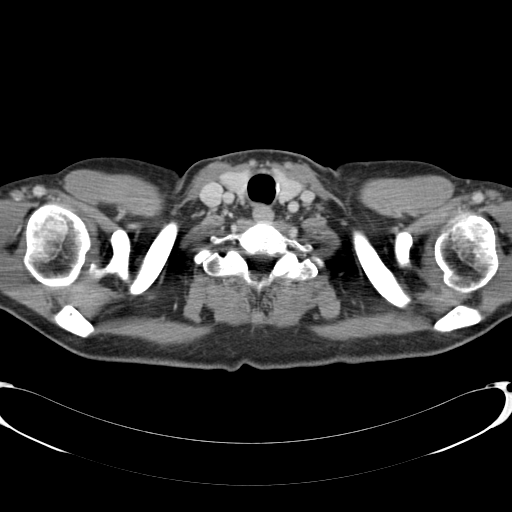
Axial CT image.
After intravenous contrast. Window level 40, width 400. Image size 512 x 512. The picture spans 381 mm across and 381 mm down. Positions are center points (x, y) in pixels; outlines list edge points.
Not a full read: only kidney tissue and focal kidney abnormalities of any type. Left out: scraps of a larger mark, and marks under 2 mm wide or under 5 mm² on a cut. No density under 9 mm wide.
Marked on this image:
This slice is roughly 25 cm above the level of the kidneys and shows no kidney.